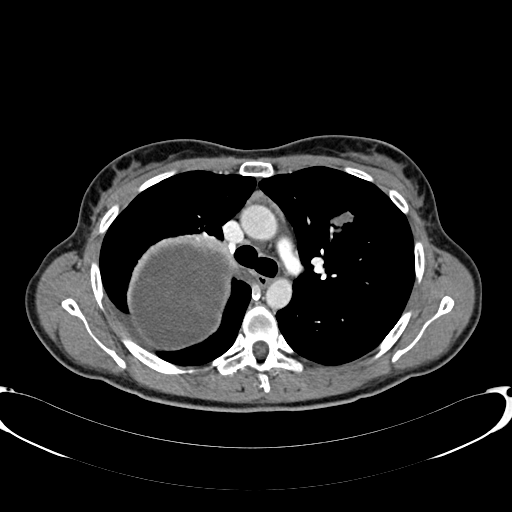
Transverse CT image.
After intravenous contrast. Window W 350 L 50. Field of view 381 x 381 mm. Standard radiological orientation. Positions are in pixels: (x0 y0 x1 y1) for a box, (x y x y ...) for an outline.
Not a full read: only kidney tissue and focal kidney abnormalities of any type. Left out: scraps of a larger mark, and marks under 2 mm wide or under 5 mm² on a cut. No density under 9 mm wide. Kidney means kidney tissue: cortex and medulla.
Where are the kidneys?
This slice is about 16 cm above the level of the kidneys and shows no kidney.
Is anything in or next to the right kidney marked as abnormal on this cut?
No.
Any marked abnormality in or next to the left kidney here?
No.